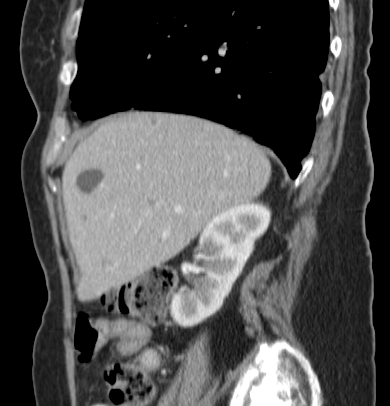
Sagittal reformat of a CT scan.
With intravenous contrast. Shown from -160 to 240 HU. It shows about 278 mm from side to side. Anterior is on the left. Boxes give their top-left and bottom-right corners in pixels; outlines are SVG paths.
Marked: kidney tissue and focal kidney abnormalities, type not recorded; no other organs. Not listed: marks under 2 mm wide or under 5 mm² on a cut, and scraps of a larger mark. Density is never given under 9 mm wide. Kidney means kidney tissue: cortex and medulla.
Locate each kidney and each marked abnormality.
Right kidney tissue: x1=169 y1=201 x2=272 y2=330.
No focal abnormality is recorded in the right kidney on this cut.